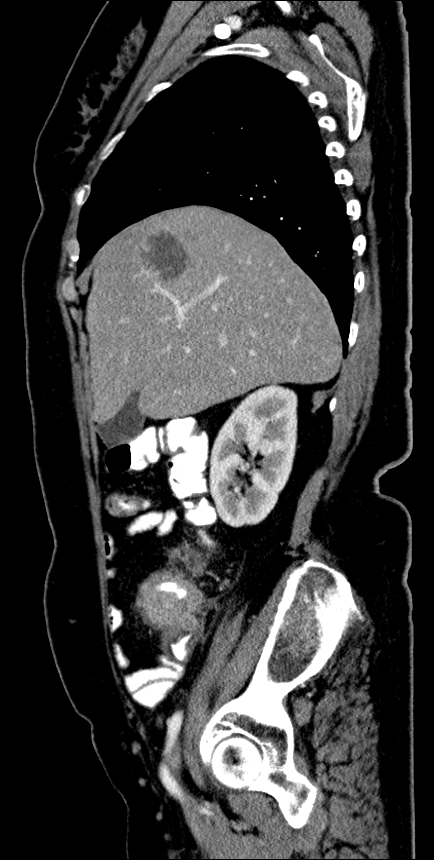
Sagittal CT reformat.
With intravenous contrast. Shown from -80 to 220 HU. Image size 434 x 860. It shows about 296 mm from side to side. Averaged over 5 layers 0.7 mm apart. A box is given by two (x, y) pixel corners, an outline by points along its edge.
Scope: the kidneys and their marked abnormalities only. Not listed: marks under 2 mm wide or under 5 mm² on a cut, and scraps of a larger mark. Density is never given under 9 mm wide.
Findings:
Right kidney tissue: outline (267, 386) (280, 386) (289, 389) (295, 393) (298, 400) (296, 408) (297, 439) (292, 468) (289, 474) (289, 478) (284, 485) (276, 505) (267, 517) (256, 525) (233, 528) (227, 525) (221, 519) (216, 507) (216, 502) (211, 494) (210, 466) (212, 451) (220, 429) (230, 417) (233, 411) (250, 394).
The right kidney shows no marked lesion here.